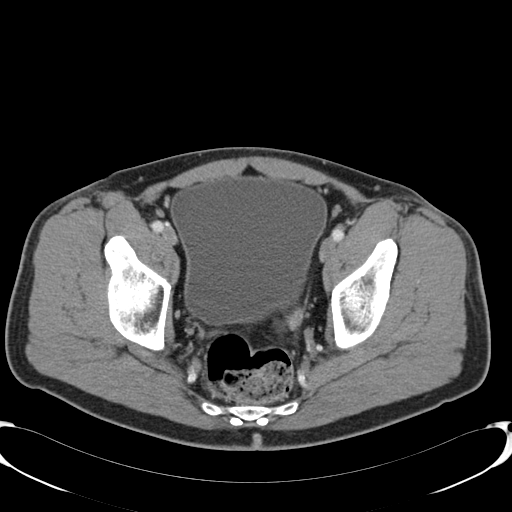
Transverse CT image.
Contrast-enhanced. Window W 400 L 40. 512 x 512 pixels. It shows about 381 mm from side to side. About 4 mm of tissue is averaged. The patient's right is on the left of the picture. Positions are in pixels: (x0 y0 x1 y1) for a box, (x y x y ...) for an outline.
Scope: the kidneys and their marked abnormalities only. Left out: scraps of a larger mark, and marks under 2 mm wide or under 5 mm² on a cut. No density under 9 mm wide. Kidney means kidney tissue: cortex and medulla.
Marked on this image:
No kidney is on this slice, which lies about 17 cm below the level of the kidneys.